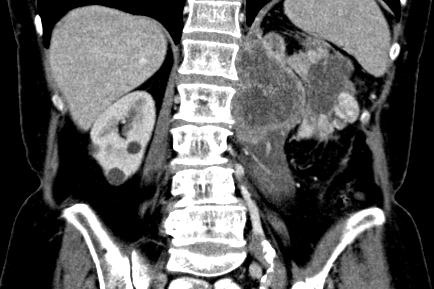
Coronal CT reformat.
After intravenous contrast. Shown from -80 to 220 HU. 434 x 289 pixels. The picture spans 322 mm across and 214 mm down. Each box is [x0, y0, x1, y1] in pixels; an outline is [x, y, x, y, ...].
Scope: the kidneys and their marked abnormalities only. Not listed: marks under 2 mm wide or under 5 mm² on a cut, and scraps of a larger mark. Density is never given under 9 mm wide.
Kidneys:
Right kidney tissue: outline [133, 91, 147, 91, 149, 93, 155, 104, 156, 118, 151, 137, 145, 149, 141, 163, 137, 170, 125, 179, 124, 173, 117, 168, 114, 168, 105, 174, 104, 168, 95, 157, 99, 149, 97, 146, 92, 144, 91, 129, 93, 127, 95, 120, 102, 112]. The left kidney is not seen on this cut.
The right kidney has a lesion of 7 mm, lateral interpolar region, at [90, 144, 100, 155].
The right kidney has a lesion of 14 mm, at [105, 166, 126, 187]; mean about 15 HU, close to water in density, darker than the nearby kidney tissue (about 150 HU).
The right kidney has a lesion of 11 mm, medial part, at [126, 140, 142, 155]; mean about 5 HU, close to water in density.